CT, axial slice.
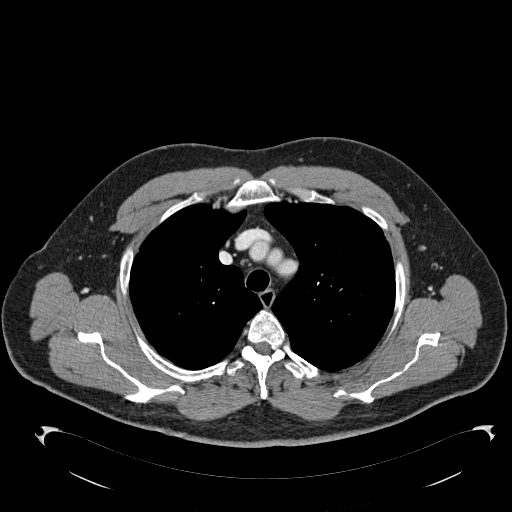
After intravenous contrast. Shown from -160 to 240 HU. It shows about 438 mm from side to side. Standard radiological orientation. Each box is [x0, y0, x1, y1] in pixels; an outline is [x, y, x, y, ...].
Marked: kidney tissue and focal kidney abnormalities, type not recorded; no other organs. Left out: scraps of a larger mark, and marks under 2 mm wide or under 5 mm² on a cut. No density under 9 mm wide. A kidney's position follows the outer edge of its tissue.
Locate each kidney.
The slice lies above the level of the kidneys, by about 22 cm; no kidney tissue is cut.
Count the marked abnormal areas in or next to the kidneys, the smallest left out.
None.